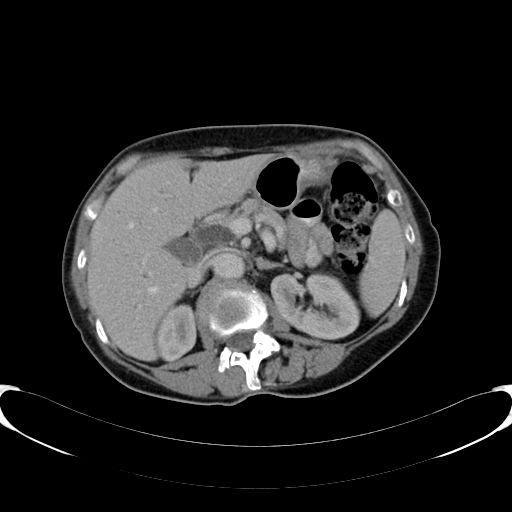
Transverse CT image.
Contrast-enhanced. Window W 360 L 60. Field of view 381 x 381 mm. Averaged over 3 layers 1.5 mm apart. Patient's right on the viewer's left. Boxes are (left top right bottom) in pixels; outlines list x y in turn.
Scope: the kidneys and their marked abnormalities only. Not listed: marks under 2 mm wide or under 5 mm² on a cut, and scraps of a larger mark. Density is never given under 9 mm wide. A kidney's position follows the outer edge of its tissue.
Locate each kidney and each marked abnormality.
Right kidney tissue: outline (183 304 189 305 194 312 194 319 196 324 196 342 193 348 178 360 172 362 164 361 160 357 158 352 159 330 168 312 175 307); the slice crosses its upper third. Left kidney tissue: outline (283 274 291 275 299 281 305 288 305 294 297 295 294 298 296 301 296 306 311 314 323 313 328 318 329 316 329 309 324 304 322 306 315 306 314 300 310 294 306 281 312 274 322 274 339 280 352 297 358 308 360 321 357 328 348 336 339 339 317 338 295 328 281 314 272 292 270 291 272 280 275 277).
No lesion is recorded in either kidney on this cut.